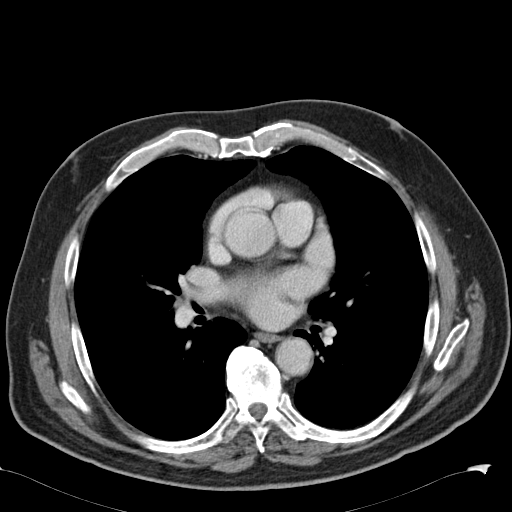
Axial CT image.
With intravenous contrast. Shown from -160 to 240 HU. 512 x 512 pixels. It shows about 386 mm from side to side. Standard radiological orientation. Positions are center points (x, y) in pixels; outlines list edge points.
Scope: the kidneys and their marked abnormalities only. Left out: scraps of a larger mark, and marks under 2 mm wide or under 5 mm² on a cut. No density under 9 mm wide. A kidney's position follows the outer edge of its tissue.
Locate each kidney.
This slice is roughly 16 cm above the level of the kidney and shows no kidney.
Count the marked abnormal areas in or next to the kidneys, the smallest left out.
None.